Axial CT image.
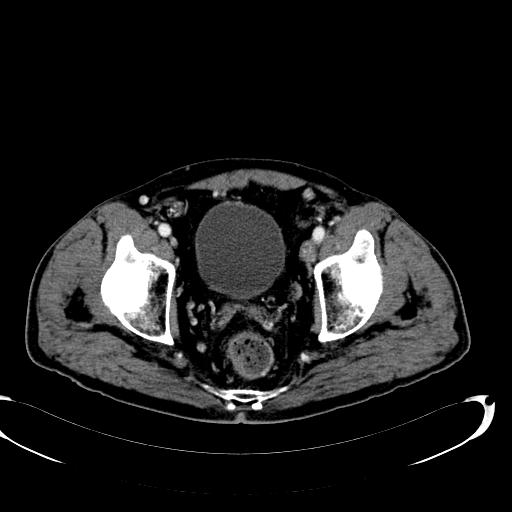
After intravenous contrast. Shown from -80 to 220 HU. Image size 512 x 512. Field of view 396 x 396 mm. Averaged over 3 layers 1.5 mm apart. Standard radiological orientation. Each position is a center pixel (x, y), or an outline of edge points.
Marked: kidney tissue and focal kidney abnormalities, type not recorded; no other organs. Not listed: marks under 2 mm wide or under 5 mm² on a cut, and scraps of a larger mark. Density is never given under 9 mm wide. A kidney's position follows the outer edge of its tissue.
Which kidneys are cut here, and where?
The slice lies below the level of the kidney, by roughly 14 cm; no kidney tissue is cut.
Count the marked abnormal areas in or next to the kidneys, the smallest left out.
None.